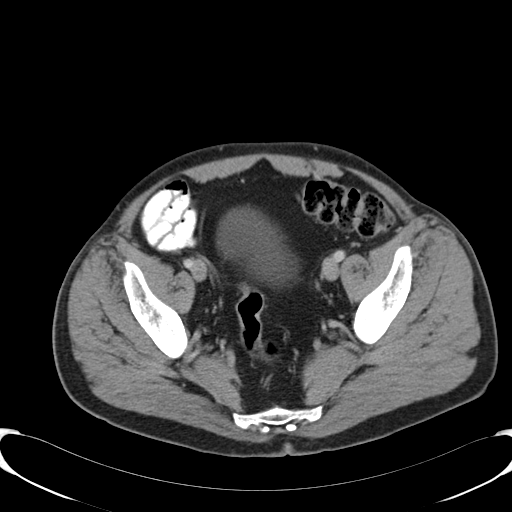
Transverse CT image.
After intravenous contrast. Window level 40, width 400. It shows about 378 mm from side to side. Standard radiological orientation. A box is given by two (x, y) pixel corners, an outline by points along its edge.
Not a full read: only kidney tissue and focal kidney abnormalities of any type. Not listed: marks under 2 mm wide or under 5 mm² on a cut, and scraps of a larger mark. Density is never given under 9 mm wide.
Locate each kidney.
The slice lies below the level of the kidney, by roughly 9 cm; no kidney tissue is cut.
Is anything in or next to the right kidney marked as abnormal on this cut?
No.
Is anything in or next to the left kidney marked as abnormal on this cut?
No.